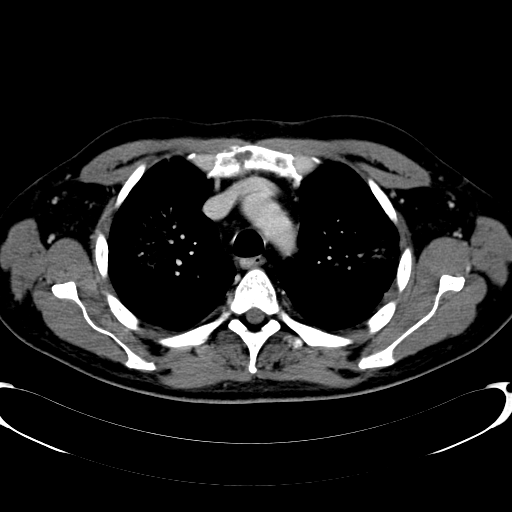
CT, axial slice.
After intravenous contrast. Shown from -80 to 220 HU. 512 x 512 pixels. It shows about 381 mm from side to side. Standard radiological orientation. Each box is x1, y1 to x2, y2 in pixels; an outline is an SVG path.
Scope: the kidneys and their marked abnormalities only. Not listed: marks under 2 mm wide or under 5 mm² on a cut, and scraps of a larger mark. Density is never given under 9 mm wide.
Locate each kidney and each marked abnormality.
The slice lies above the level of the kidneys, by roughly 18 cm; no kidney tissue is cut.